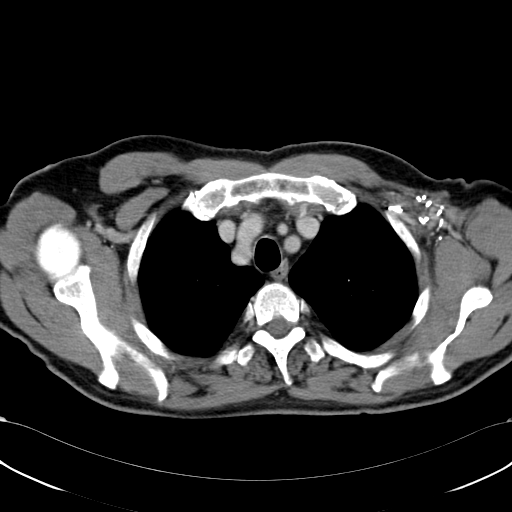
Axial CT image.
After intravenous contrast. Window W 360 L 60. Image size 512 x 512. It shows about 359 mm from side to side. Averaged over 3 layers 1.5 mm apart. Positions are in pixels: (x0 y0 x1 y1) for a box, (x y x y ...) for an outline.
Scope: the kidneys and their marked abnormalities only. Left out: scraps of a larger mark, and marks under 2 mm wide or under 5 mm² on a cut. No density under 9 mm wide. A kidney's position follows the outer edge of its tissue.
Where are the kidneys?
This slice is about 24 cm above the level of the kidneys and shows no kidney.
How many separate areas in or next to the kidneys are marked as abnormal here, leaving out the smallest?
None.